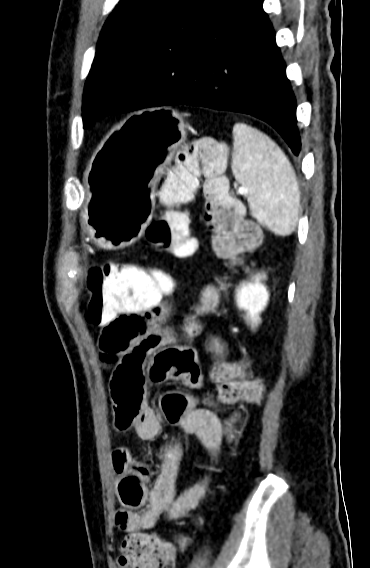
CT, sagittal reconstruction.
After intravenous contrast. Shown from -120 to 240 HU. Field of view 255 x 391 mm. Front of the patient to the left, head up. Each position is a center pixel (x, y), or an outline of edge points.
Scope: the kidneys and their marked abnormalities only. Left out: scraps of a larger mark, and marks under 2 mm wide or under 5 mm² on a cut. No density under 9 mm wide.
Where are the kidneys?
Left kidney tissue: outline (255, 279) (260, 280) (265, 285) (269, 295) (268, 301) (260, 315) (260, 322) (253, 325) (250, 323) (247, 317) (247, 314) (238, 306) (236, 301) (236, 293) (242, 284) (253, 281).
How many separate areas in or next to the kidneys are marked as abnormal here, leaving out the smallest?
None.
No focal abnormality is marked in the left kidney on this image.